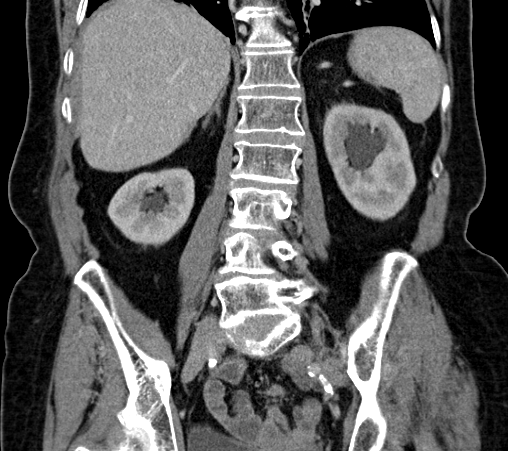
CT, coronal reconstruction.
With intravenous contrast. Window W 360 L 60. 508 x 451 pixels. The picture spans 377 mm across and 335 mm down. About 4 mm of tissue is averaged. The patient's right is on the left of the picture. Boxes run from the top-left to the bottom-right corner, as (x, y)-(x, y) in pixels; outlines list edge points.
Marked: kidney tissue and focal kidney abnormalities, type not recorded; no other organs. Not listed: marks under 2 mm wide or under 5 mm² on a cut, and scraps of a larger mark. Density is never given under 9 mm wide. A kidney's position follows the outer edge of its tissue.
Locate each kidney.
Right kidney tissue: (106, 167)-(197, 246). Left kidney (321, 102)-(418, 222).
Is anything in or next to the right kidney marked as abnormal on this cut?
No. No focal abnormality is marked in the right kidney on this image.
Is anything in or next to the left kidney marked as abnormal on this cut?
No. No abnormality is recorded in the left kidney on this cut.